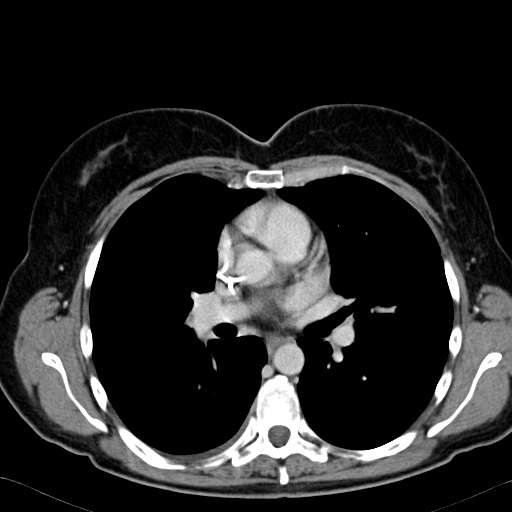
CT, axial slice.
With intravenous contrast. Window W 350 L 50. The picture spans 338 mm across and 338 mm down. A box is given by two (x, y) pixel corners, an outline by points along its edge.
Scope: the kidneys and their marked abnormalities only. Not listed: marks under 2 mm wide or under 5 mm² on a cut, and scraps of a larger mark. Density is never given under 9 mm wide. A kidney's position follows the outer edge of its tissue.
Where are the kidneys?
No kidney is on this slice, which lies about 12 cm above the level of the kidneys.
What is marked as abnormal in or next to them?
None.